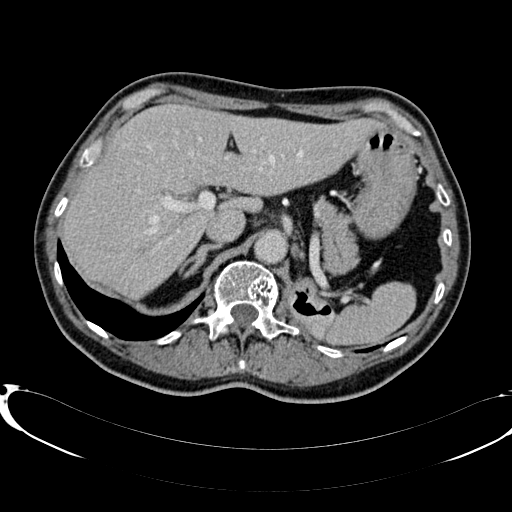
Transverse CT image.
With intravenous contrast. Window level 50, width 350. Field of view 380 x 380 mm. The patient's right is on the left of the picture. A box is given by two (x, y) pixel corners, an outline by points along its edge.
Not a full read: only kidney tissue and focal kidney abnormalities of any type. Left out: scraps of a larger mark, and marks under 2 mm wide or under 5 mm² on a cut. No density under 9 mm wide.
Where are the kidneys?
No kidney is on this slice, which lies roughly 3 cm above the level of the kidney.
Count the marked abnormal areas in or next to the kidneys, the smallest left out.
None.